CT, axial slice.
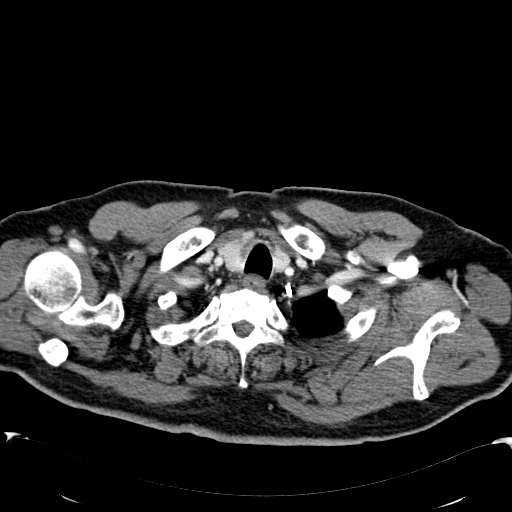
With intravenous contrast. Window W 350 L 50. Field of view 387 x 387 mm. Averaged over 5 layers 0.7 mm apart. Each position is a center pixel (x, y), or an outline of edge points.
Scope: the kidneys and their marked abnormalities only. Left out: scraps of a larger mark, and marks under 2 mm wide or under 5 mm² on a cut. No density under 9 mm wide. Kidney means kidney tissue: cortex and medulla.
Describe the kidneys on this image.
This slice is roughly 25 cm above the level of the kidneys and shows no kidney.